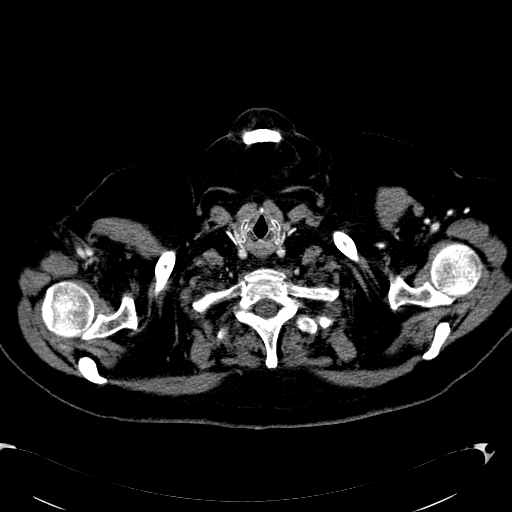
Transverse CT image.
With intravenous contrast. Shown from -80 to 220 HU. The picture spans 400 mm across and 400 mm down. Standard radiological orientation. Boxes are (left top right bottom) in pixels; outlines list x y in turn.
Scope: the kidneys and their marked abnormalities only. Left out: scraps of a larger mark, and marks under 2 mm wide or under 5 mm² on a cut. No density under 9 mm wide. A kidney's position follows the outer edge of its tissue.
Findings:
The slice lies above the level of the kidneys, by roughly 25 cm; no kidney tissue is cut.